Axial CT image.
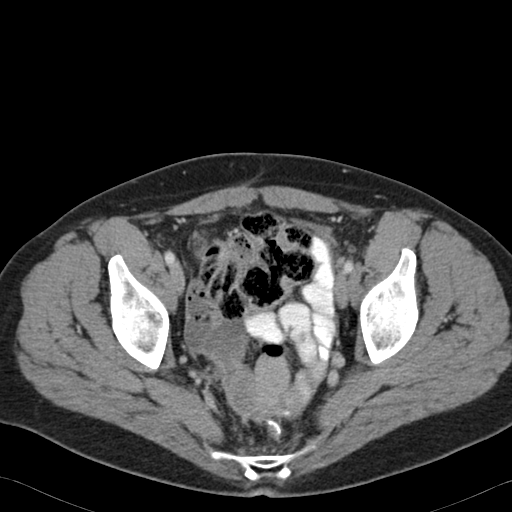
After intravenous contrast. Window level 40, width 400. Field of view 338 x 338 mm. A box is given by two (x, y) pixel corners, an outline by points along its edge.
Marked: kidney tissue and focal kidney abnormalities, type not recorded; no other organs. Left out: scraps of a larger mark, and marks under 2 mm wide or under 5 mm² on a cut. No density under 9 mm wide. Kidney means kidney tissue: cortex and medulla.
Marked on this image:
The slice lies below the level of the kidneys, by roughly 12 cm; no kidney tissue is cut.